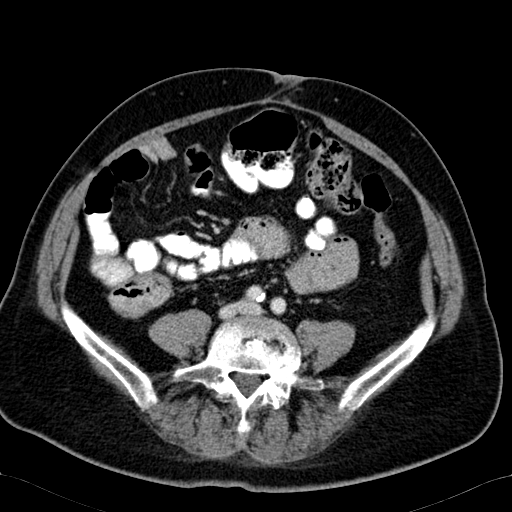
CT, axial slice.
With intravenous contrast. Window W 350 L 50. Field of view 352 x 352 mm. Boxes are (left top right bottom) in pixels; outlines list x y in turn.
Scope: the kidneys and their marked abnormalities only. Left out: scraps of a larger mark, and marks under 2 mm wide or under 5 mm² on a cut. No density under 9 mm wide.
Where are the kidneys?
No kidney is on this slice, which lies roughly 3 cm below the level of the kidney.
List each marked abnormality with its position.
None.